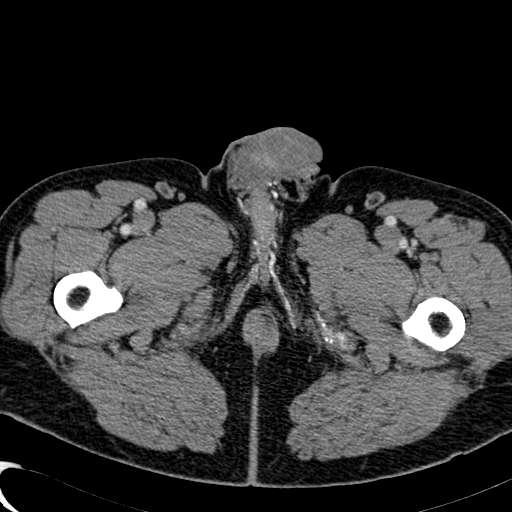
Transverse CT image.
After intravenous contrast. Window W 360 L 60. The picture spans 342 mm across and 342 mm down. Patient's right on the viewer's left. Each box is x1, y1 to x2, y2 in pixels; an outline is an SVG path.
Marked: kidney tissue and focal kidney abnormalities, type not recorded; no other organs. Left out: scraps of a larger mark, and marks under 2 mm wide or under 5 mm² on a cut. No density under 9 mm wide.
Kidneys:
The slice lies below the level of the kidneys, by roughly 22 cm; no kidney tissue is cut.